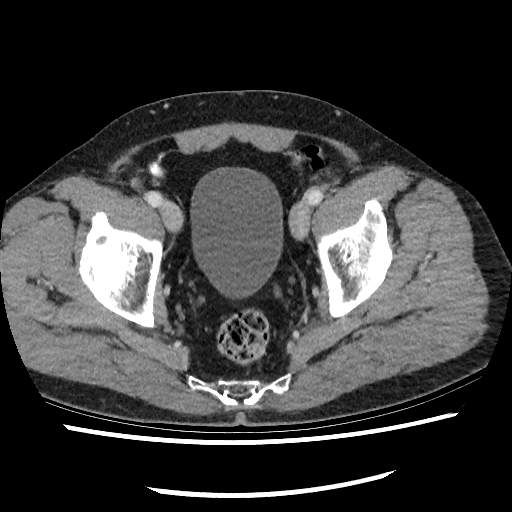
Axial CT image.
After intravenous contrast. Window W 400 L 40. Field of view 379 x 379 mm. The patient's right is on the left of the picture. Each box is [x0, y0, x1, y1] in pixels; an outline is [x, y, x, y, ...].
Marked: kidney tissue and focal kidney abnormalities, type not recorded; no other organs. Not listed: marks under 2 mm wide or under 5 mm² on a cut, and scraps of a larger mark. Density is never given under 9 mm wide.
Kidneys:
No kidney is on this slice, which lies about 15 cm below the level of the kidneys.